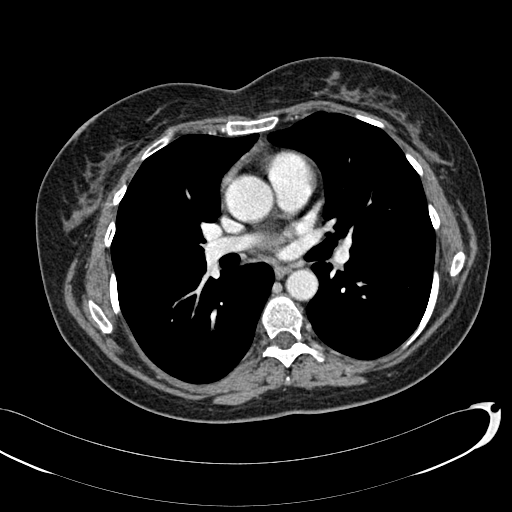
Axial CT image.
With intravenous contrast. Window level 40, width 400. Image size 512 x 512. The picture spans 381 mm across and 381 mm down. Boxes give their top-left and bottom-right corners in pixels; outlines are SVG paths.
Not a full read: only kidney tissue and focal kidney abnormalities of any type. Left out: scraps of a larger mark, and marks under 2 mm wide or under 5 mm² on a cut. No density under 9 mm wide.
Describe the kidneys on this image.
No kidney is on this slice, which lies about 15 cm above the level of the kidneys.